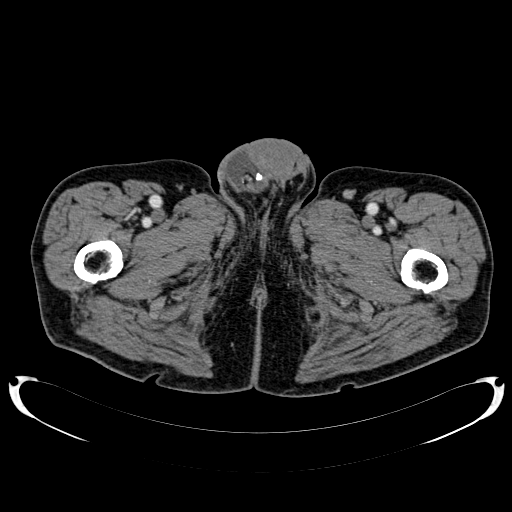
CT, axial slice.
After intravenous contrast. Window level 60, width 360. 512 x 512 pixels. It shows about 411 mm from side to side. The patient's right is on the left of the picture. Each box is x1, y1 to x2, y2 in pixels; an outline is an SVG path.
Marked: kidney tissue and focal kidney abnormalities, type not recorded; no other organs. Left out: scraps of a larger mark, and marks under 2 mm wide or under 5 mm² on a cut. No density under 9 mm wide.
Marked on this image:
No kidney is on this slice, which lies roughly 23 cm below the level of the kidneys.